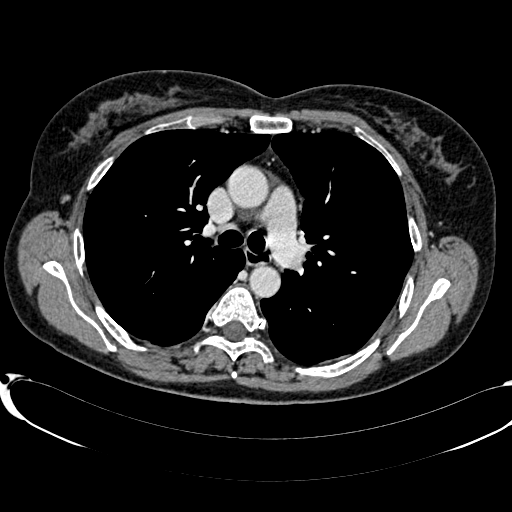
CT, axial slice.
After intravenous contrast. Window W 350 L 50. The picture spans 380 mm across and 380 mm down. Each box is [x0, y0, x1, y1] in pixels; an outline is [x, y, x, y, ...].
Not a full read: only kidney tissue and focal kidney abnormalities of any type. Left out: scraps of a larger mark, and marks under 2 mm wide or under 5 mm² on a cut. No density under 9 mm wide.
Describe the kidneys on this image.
This slice is about 19 cm above the level of the kidneys and shows no kidney.